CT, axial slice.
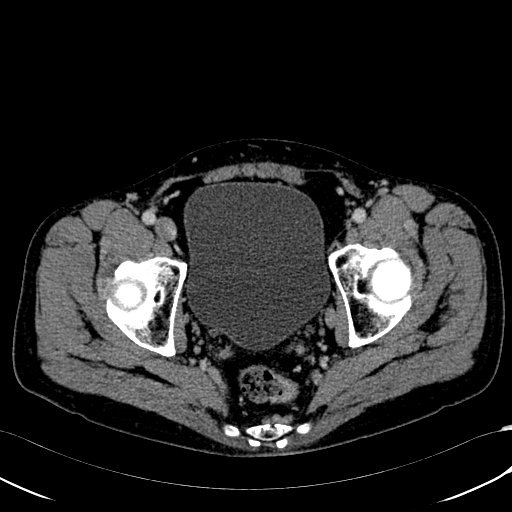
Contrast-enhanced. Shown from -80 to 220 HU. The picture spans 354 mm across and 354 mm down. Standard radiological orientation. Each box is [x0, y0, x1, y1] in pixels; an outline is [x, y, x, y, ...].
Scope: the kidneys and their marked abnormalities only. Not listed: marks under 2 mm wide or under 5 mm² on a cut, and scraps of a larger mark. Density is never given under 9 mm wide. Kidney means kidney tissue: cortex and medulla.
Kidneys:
This slice is roughly 15 cm below the level of the kidneys and shows no kidney.